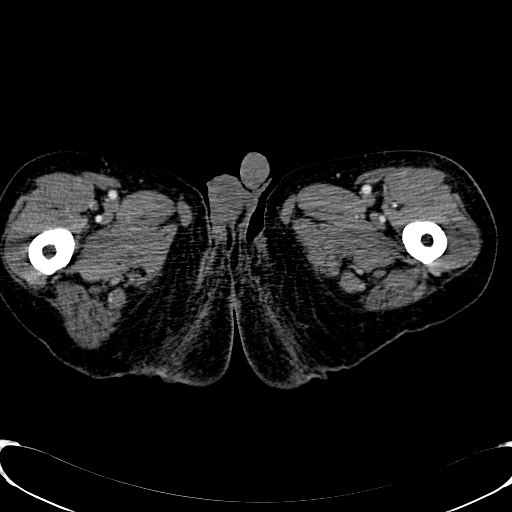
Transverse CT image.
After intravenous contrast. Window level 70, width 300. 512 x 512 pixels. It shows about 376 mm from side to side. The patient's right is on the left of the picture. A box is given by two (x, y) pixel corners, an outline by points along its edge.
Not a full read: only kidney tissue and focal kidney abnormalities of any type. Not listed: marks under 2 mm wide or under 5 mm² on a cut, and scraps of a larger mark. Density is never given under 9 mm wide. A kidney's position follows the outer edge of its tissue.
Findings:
No kidney is on this slice, which lies roughly 25 cm below the level of the kidneys.